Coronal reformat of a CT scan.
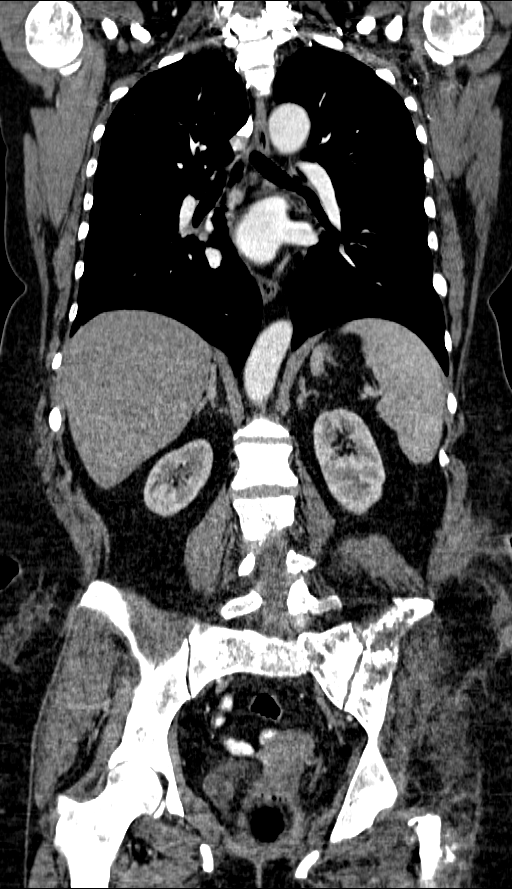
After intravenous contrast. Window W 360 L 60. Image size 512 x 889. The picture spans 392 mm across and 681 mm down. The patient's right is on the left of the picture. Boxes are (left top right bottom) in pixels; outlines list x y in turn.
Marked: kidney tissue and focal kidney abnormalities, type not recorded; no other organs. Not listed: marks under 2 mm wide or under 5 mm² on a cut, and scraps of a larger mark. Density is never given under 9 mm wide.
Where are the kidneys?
The right renal parenchyma is at (142 437 215 517). The left renal parenchyma is at (311 406 388 515).
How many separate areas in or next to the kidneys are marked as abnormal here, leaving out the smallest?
None.
No focal abnormality is recorded in either kidney on this cut.